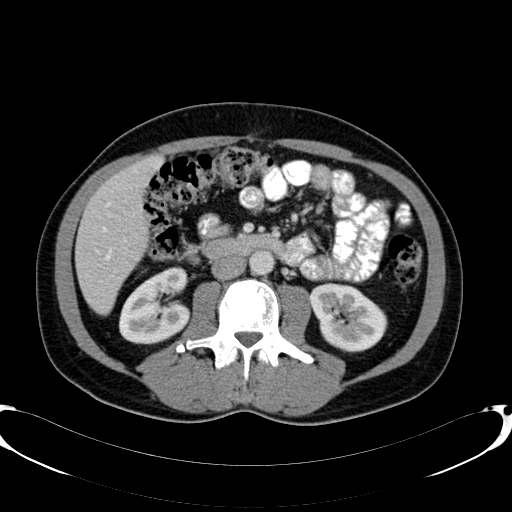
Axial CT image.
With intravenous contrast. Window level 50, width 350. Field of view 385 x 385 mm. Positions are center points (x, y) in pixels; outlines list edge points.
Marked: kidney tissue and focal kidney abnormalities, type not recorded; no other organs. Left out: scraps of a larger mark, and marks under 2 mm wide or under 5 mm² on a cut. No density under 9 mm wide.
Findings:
Right kidney tissue: outline (172, 268) (181, 268) (186, 270) (186, 283) (182, 290) (176, 294) (156, 295) (155, 308) (157, 309) (158, 313) (158, 309) (167, 309) (176, 306) (173, 304) (181, 304) (186, 309) (188, 308) (188, 312) (190, 314) (188, 323) (178, 332) (160, 342) (140, 344) (125, 339) (121, 335) (119, 330) (121, 310) (125, 302) (142, 284) (151, 278) (162, 274) (166, 270), at the level of its interpolar region. Left kidney tissue: outline (323, 284) (340, 284) (351, 286) (356, 288) (361, 293) (363, 293) (363, 295) (367, 299) (377, 305) (383, 312) (387, 322) (383, 338) (370, 348) (363, 351) (347, 351) (337, 347) (326, 340) (323, 337) (320, 330) (321, 322) (319, 318) (316, 317) (315, 312) (313, 311) (313, 308) (310, 303) (312, 290) (315, 287) (318, 287) (319, 285).
No focal abnormality is marked in either kidney on this image.